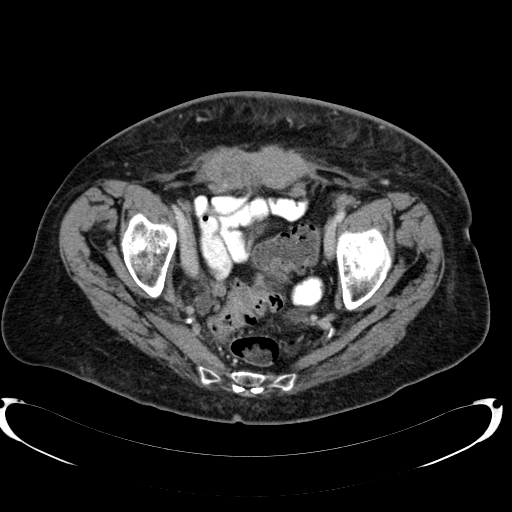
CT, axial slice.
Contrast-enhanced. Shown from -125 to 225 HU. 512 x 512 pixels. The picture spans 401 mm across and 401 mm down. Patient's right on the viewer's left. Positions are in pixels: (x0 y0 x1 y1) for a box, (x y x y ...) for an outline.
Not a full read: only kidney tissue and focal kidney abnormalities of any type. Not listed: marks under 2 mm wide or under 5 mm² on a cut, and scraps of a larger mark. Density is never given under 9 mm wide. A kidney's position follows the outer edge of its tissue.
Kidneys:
The slice lies below the level of the kidneys, by about 11 cm; no kidney tissue is cut.